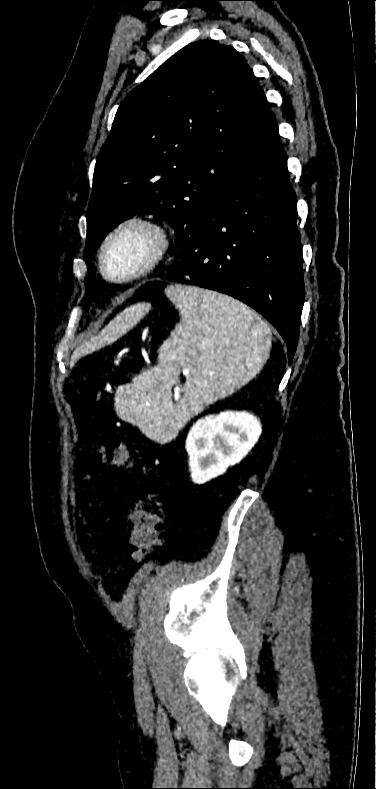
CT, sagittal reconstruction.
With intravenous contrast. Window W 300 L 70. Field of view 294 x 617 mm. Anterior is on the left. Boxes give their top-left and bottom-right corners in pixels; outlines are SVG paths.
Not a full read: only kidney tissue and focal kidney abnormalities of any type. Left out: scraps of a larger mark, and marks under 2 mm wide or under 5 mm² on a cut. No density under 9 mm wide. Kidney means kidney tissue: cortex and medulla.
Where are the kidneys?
Left kidney tissue: outline M231 411L245 412L258 418L259 423L262 424V433L256 443L253 445V447L240 461L230 466L222 474L199 485L195 481L192 473L190 467V460L186 447L189 439V434L193 427L199 421L207 416Z.
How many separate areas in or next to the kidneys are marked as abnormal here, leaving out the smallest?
None.
No focal abnormality is recorded in the left kidney on this cut.